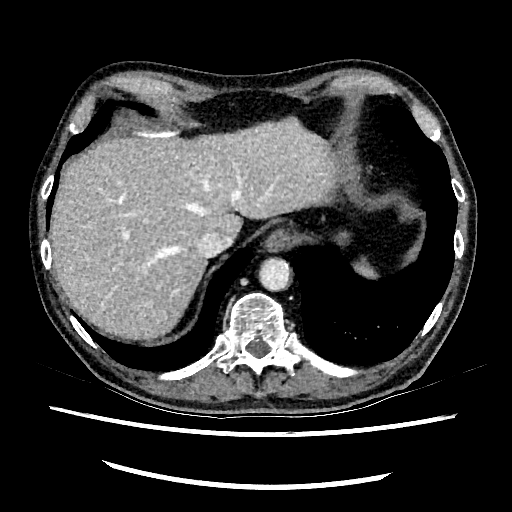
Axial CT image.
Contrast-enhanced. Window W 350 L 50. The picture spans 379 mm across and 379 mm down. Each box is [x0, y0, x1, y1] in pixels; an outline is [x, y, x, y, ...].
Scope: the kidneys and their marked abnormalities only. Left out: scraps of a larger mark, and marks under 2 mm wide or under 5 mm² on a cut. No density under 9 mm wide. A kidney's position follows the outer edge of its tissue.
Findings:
This slice is about 4 cm above the level of the kidneys and shows no kidney.